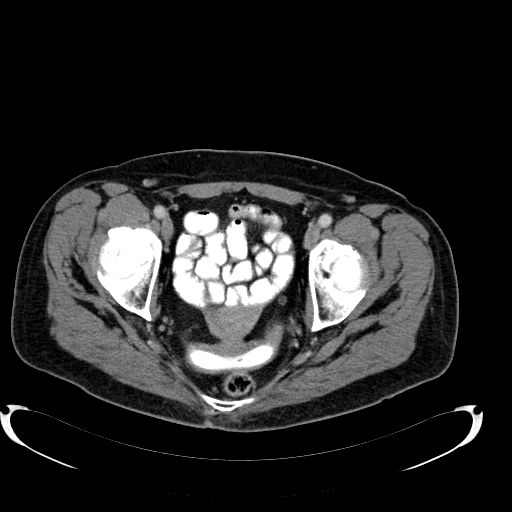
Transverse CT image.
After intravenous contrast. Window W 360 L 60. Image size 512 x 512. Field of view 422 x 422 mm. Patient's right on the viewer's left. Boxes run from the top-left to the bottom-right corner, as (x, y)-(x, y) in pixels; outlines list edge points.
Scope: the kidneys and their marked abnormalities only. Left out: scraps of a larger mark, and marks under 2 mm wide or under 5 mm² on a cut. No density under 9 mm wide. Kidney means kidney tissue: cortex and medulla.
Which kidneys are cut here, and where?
This slice is about 16 cm below the level of the kidneys and shows no kidney.
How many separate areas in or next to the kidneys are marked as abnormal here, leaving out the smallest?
None.